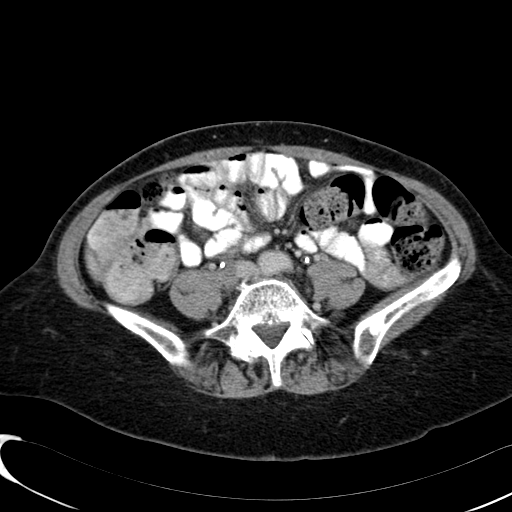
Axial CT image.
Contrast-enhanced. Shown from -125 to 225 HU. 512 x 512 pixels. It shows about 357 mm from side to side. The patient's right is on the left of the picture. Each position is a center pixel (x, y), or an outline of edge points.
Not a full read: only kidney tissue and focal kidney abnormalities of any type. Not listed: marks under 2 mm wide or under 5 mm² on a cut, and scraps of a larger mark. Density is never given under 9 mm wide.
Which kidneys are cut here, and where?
This slice is roughly 4 cm below the level of the kidneys and shows no kidney.
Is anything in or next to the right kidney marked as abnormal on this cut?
No.
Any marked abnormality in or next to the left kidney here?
No.